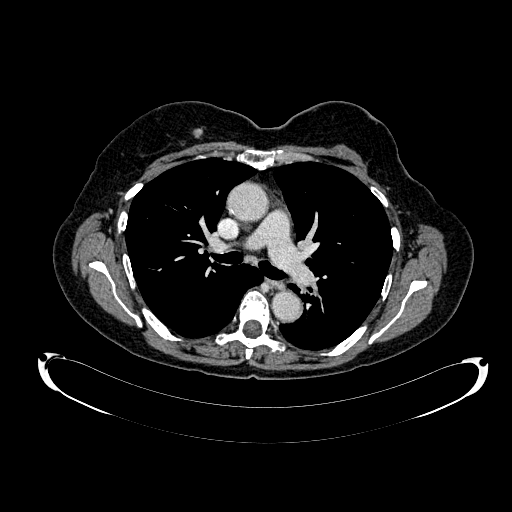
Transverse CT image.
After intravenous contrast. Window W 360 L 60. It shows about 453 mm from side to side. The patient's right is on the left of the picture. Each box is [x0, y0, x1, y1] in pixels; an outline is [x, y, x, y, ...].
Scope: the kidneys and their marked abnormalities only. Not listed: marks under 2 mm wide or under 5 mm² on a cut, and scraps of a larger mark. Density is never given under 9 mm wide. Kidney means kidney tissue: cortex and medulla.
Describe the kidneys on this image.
No kidney is on this slice, which lies about 17 cm above the level of the kidneys.